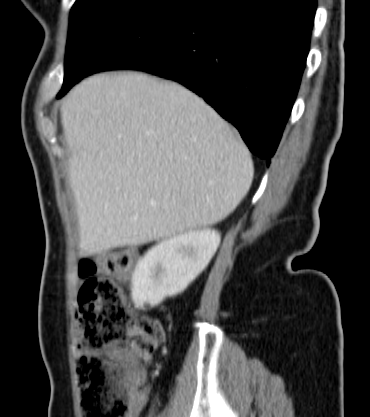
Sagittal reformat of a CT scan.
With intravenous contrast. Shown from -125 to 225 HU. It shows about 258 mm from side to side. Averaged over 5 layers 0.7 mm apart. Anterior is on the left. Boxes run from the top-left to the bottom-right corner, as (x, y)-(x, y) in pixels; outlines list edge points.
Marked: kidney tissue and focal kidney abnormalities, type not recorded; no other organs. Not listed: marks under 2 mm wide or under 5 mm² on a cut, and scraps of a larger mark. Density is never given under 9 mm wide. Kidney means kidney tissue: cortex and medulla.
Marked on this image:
Right kidney tissue: (130, 227)-(222, 309).
Lesion of the right kidney, 6 mm, at (142, 301)-(153, 312).